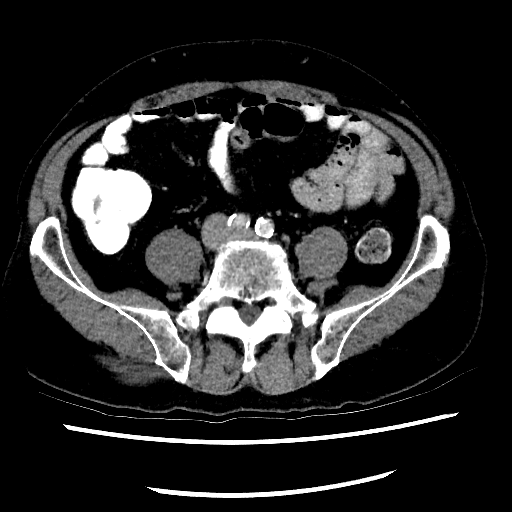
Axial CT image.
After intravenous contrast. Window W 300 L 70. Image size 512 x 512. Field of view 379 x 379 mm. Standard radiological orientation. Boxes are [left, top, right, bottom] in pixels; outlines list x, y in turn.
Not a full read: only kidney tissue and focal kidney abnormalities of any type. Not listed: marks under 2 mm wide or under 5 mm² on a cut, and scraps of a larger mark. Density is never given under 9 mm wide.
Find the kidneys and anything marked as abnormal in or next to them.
The slice lies below the level of the kidneys, by about 6 cm; no kidney tissue is cut.